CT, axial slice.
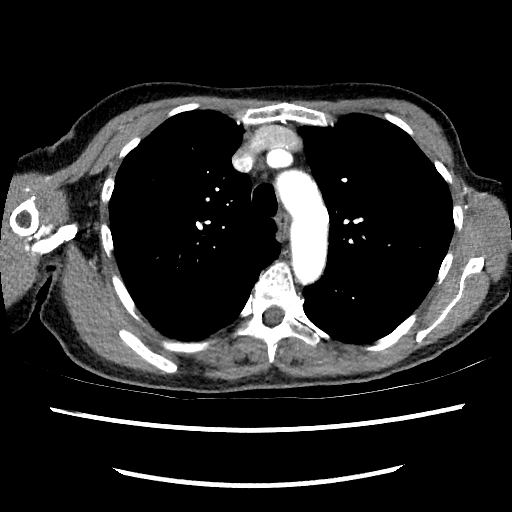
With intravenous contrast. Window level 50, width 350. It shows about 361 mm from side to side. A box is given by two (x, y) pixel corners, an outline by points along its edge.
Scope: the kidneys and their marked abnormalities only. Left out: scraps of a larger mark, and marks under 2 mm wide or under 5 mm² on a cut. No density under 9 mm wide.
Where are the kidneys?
The slice lies above the level of the kidneys, by about 15 cm; no kidney tissue is cut.
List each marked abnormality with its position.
None.